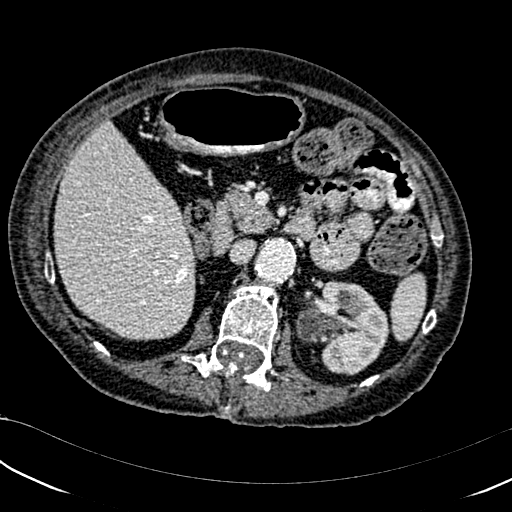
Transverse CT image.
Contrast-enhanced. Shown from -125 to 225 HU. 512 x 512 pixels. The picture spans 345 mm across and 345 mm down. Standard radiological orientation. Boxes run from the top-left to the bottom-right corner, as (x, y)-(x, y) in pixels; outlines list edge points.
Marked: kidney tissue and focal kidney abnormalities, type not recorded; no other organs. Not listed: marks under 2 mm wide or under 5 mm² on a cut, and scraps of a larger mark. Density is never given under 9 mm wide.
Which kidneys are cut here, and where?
The right kidney is absent. Left kidney tissue: outline (329, 282) (355, 283) (356, 285) (359, 285) (362, 288) (364, 288) (374, 298) (375, 303) (383, 310) (384, 314) (386, 315) (387, 323) (389, 324) (389, 334) (387, 335) (386, 343) (384, 344) (380, 355) (372, 363) (370, 367) (366, 368) (364, 371) (359, 372) (358, 374) (344, 374) (343, 372) (334, 372) (328, 370) (324, 362) (322, 361) (322, 353) (324, 352) (326, 346) (330, 344) (332, 341) (336, 340) (340, 335) (349, 334) (350, 332) (354, 331) (355, 327) (352, 324) (354, 324) (356, 322) (349, 318) (349, 316) (343, 310) (329, 307) (329, 305) (326, 303) (326, 301) (324, 300) (324, 295) (322, 292) (324, 291) (326, 283), cut through its middle third.
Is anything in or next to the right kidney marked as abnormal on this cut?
No.
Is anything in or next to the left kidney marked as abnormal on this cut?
Yes. The left kidney has a focal abnormality of 11 x 10 mm, anterior part, at (336, 290)-(352, 306); about 15 HU inside, near water density, hypodense to the adjacent parenchyma (105 HU).